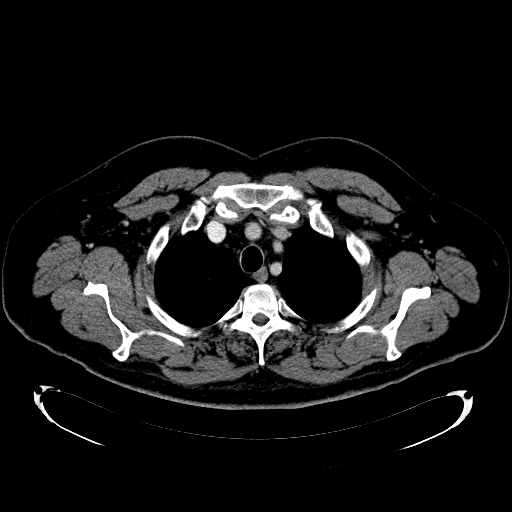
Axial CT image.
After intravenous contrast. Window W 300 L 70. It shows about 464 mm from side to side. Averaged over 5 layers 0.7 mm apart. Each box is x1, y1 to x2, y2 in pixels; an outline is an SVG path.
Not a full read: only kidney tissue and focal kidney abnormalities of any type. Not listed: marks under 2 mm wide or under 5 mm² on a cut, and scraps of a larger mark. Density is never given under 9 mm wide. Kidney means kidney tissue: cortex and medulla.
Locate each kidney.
No kidney is on this slice, which lies roughly 25 cm above the level of the kidneys.
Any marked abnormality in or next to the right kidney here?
No.
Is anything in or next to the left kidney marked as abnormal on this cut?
No.